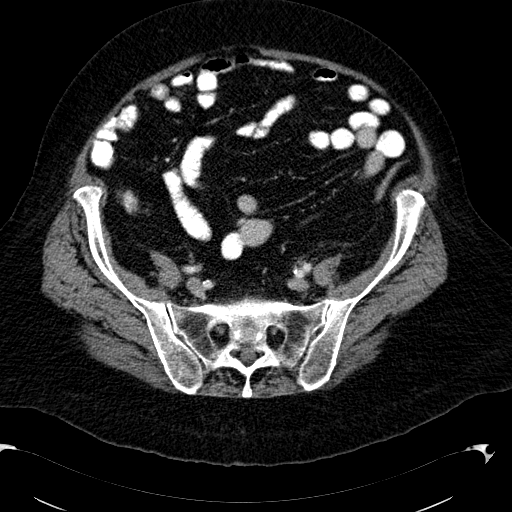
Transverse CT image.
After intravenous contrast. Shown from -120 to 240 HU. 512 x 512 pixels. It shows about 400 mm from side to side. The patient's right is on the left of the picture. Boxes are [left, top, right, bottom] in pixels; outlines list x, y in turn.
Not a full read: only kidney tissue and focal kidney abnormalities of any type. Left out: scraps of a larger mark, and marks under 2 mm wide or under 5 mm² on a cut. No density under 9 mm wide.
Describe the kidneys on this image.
No kidney is on this slice, which lies about 8 cm below the level of the kidneys.